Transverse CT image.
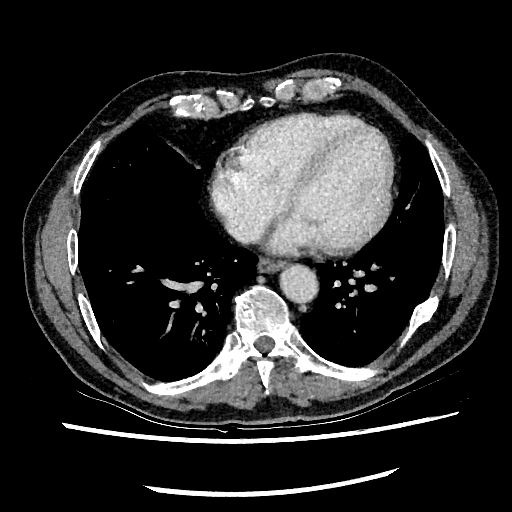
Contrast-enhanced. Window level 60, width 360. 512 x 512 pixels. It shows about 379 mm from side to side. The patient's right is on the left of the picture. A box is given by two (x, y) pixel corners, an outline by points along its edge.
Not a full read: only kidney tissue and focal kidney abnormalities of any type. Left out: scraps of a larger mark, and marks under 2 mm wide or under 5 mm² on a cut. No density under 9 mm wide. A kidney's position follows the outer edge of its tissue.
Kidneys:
The slice lies above the level of the kidneys, by about 10 cm; no kidney tissue is cut.